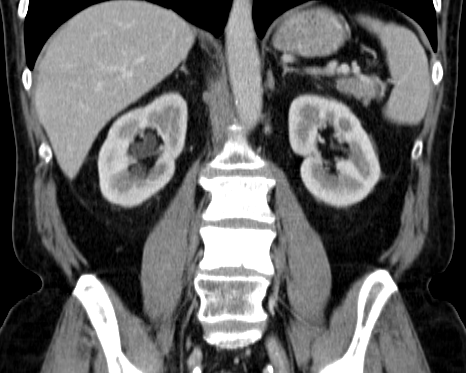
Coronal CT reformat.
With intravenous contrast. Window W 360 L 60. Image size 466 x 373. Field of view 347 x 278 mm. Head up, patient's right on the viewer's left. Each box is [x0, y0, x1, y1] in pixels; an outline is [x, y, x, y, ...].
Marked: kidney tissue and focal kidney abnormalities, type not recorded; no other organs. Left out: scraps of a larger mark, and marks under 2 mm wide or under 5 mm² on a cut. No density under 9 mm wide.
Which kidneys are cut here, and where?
Right kidney tissue: outline [170, 93, 179, 94, 185, 101, 187, 106, 187, 127, 185, 145, 174, 162, 173, 177, 158, 193, 139, 206, 127, 207, 118, 206, 111, 203, 104, 197, 100, 189, 98, 164, 100, 149, 107, 137, 111, 126, 119, 117, 124, 115, 128, 111, 144, 107, 162, 95]. Left kidney tissue: outline [300, 95, 317, 95, 344, 104, 357, 117, 362, 127, 368, 134, 377, 153, 378, 162, 380, 165, 380, 179, 372, 191, 360, 202, 344, 208, 331, 206, 315, 198, 306, 188, 301, 176, 303, 158, 292, 149, 289, 139, 289, 110, 291, 103].
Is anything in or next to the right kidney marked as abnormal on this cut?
No. No abnormality is recorded in the right kidney on this cut.
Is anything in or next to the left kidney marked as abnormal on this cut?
No. The left kidney shows no marked abnormality here.